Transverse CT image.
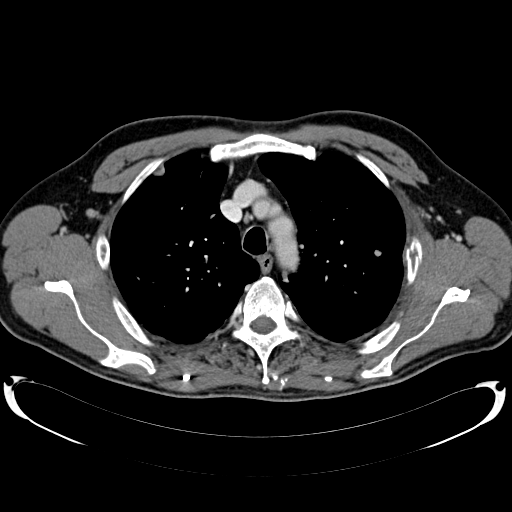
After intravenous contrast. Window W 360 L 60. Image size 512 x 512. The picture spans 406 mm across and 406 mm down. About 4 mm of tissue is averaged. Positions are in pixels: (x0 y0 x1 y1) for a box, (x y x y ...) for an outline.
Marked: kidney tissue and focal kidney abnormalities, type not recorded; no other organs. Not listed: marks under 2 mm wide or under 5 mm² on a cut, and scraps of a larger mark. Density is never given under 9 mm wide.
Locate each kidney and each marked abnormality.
This slice is about 23 cm above the level of the kidneys and shows no kidney.